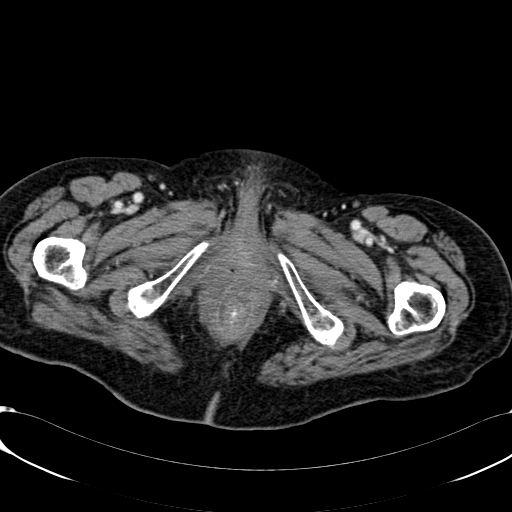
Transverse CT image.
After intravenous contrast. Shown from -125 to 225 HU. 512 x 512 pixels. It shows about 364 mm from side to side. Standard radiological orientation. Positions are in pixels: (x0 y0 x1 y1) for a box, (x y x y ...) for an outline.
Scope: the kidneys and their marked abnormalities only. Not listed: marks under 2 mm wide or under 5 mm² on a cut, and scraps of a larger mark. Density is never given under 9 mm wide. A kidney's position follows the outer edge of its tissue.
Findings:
This slice is about 21 cm below the level of the kidneys and shows no kidney.